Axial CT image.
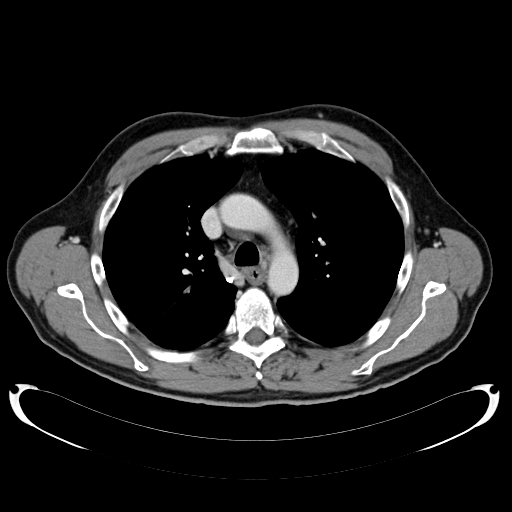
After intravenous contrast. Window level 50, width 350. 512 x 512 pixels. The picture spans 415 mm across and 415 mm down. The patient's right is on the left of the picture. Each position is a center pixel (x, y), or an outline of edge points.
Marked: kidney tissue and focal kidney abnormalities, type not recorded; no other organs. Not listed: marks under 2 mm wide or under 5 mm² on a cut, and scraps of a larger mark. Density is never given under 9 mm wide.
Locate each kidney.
No kidney is on this slice, which lies roughly 17 cm above the level of the kidneys.
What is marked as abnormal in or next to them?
None.